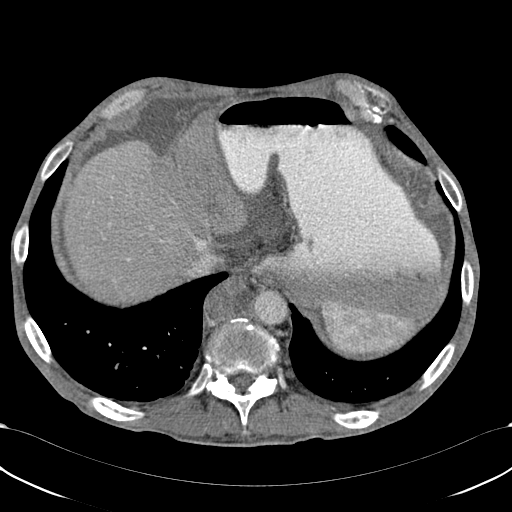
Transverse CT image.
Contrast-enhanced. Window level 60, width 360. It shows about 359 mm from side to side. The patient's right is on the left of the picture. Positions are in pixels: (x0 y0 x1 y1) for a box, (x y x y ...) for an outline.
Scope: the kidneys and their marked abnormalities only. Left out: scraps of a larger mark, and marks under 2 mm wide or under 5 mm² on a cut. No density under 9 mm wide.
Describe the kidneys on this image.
No kidney is on this slice, which lies about 7 cm above the level of the kidney.